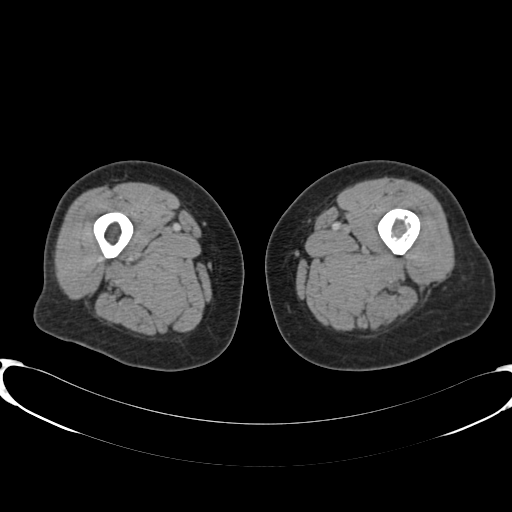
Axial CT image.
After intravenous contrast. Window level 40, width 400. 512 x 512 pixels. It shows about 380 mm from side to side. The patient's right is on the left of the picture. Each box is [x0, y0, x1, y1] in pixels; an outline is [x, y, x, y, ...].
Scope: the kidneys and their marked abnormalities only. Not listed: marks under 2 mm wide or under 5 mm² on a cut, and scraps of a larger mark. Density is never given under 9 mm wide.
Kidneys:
This slice is roughly 30 cm below the level of the kidneys and shows no kidney.